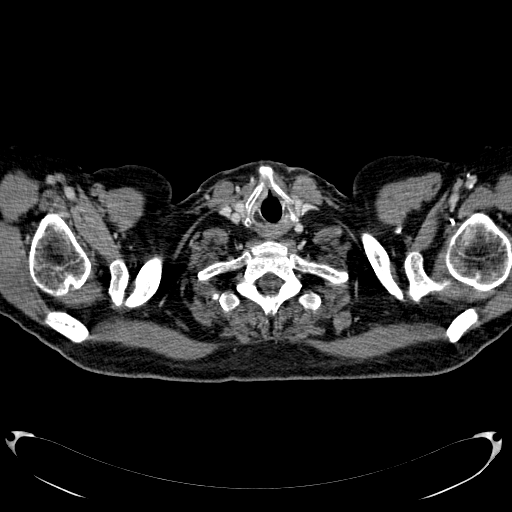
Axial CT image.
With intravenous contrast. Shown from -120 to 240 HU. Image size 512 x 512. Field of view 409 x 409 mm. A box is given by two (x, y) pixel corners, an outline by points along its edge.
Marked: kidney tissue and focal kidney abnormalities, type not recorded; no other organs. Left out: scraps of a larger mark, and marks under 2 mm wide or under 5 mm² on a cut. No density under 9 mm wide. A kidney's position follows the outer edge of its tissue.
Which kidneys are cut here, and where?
This slice is about 26 cm above the level of the kidneys and shows no kidney.
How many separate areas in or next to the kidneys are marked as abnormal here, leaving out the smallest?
None.